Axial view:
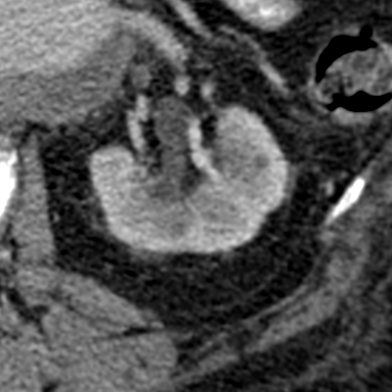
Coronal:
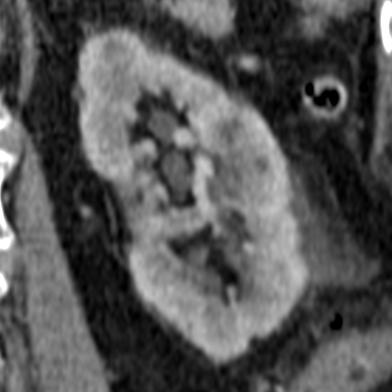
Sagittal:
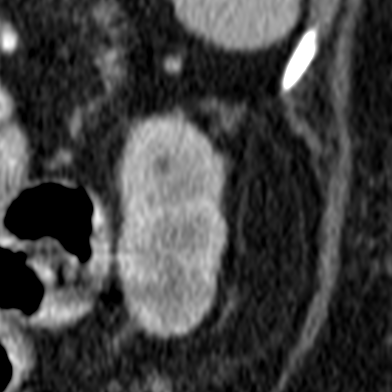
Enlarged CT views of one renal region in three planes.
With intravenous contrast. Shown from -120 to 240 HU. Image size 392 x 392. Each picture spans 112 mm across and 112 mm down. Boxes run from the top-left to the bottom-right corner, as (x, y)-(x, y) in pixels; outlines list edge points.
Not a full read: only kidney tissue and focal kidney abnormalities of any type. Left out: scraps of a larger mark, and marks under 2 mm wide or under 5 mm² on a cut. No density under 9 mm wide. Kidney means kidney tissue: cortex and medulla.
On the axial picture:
Left kidney tissue: (84, 103)-(292, 258), cut through its interpolar region.
- Left renal focal abnormality, at (252, 153)-(270, 172); under 5 mm on this cut.
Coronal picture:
Left kidney tissue: outline (98, 28) (128, 28) (154, 48) (166, 50) (172, 58) (180, 60) (192, 70) (200, 71) (216, 81) (225, 90) (243, 101) (251, 103) (254, 109) (266, 120) (285, 156) (290, 185) (289, 210) (296, 228) (297, 243) (302, 260) (304, 272) (303, 290) (298, 303) (288, 315) (279, 332) (270, 334) (266, 338) (258, 339) (239, 359) (231, 364) (213, 364) (207, 355) (199, 353) (192, 344) (188, 343) (181, 334) (176, 332) (142, 301) (136, 290) (135, 283) (130, 278) (127, 256) (134, 239) (134, 208) (140, 203) (155, 207) (174, 219) (172, 231) (158, 247) (160, 267) (168, 269) (170, 267) (168, 261) (180, 260) (186, 269) (200, 272) (199, 283) (207, 286) (211, 295) (225, 296) (243, 287) (245, 277) (245, 252) (243, 247) (245, 232) (242, 221) (237, 213) (227, 206) (224, 195) (217, 184) (220, 178) (220, 168) (212, 163) (208, 155) (195, 146) (195, 141) (190, 136) (193, 130) (183, 107) (179, 102) (172, 99) (173, 94) (169, 91) (154, 91) (147, 96) (140, 105) (137, 121) (130, 131) (130, 140) (135, 145) (139, 156) (140, 176) (137, 187) (116, 187) (100, 175) (93, 165) (88, 163) (82, 142) (82, 107) (87, 94) (79, 82) (79, 61) (87, 36).
Focal abnormality of the left kidney, at (72, 84)-(89, 104); under 5 mm on this cut.
Focal abnormality of the left kidney, upper pole, at (100, 36)-(125, 52).
Left renal focal abnormality, at (156, 257)-(173, 272); smaller than 5 mm in this plane.
8 x 6 mm focal abnormality of the left kidney, lateral part, at (217, 114)-(244, 145).
Left renal focal abnormality, at (253, 158)-(270, 172); under 5 mm on this cut.
Focal abnormality of the left kidney, lateral part, 8 x 7 mm, at (289, 189)-(312, 219).
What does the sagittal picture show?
Left kidney (113, 112)-(231, 342).
Left renal focal abnormality, at (155, 158)-(171, 171); smaller than 5 mm in this plane.
Focal abnormality of the left kidney, at (203, 285)-(218, 302); smaller than 5 mm in this plane.
The focal abnormality at (252, 153)-(270, 172) (axial), (253, 158)-(270, 172) (coronal) and (155, 158)-(171, 171) (sagittal) is one and the same: left kidney, lateral interpolar region, axial size under 5 mm.